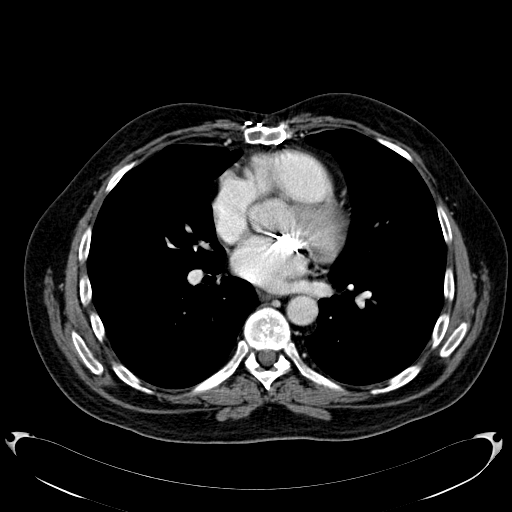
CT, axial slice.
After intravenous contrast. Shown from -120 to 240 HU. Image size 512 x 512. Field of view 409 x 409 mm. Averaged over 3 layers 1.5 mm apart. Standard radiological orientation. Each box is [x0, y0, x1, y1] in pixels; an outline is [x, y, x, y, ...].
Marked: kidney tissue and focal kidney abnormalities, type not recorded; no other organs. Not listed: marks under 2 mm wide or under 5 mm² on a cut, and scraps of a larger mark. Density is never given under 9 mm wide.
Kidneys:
The slice lies above the level of the kidneys, by roughly 9 cm; no kidney tissue is cut.